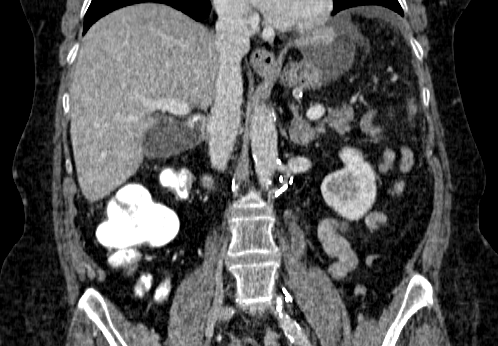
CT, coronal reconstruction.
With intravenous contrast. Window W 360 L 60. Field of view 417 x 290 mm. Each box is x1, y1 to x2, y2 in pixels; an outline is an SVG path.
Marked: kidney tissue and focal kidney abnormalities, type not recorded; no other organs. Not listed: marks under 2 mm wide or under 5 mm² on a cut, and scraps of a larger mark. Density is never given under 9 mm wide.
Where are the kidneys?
The right kidney is not seen on this cut. Left kidney tissue: outline M346 149L359 152L362 158L374 170L375 174L376 192L374 202L367 211V213H365L358 220H350L347 217H343L332 209L325 202L323 193L321 191V185L324 179L334 170H341L344 167L345 164L342 159V153Z.
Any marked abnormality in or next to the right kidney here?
No.
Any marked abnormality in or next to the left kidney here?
No. The left kidney shows no marked lesion here.